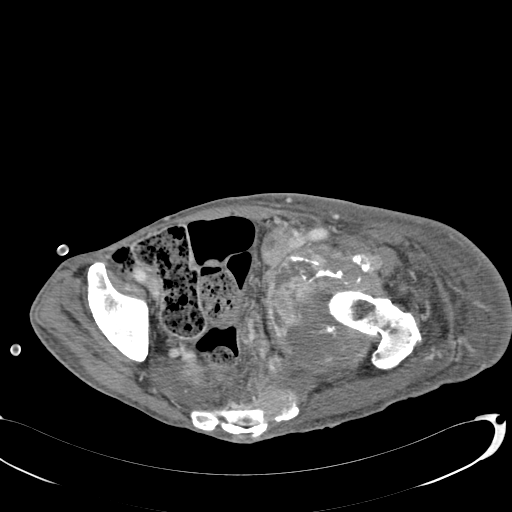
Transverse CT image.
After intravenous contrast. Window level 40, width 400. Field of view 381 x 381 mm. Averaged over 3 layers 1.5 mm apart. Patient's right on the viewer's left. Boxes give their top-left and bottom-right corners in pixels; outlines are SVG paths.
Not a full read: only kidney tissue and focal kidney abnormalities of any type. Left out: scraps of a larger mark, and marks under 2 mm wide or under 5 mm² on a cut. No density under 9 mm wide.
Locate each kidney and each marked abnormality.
This slice is about 9 cm below the level of the kidney and shows no kidney.